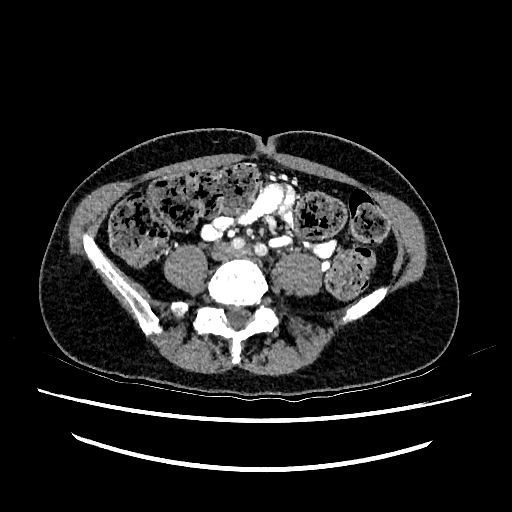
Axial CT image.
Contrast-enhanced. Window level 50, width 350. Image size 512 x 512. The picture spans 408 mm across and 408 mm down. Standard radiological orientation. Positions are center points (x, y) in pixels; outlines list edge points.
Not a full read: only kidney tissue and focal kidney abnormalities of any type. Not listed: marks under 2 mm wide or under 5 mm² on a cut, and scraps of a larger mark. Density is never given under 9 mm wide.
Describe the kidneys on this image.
No kidney is on this slice, which lies about 4 cm below the level of the kidneys.